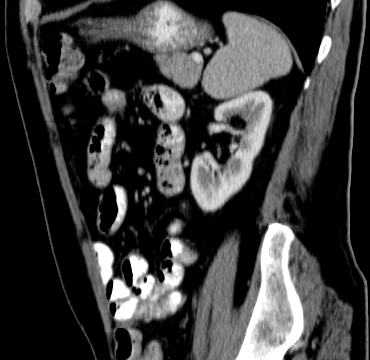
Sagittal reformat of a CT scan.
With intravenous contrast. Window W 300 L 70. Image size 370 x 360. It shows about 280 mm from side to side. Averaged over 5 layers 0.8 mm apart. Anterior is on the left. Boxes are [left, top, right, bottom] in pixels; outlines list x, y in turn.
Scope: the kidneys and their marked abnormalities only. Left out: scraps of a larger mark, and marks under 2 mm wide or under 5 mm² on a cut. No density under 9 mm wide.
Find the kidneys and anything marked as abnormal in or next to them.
Left kidney tissue: [189, 89, 274, 214].